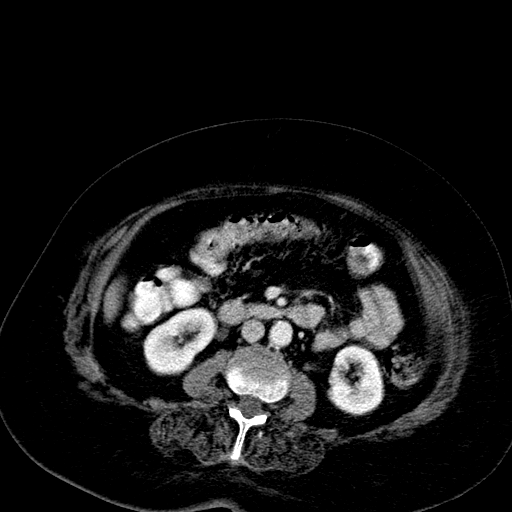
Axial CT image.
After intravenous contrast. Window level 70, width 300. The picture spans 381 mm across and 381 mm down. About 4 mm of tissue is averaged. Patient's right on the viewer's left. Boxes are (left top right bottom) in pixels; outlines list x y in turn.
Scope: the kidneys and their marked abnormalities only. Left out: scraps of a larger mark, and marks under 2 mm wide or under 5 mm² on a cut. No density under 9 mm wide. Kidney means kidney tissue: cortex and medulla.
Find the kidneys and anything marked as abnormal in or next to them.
Right kidney (143 307 218 376). Left kidney (327 345 386 416).
No focal abnormality is marked in either kidney on this image.